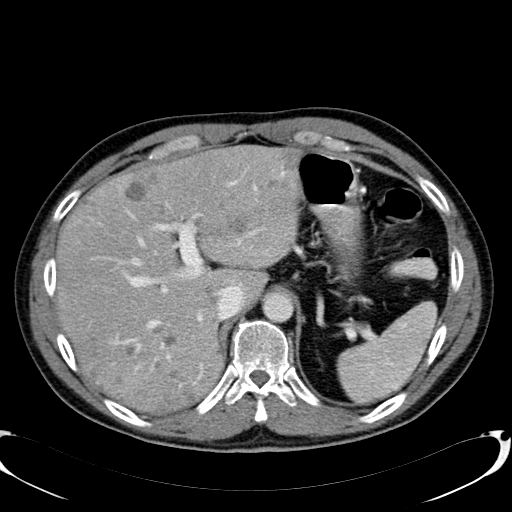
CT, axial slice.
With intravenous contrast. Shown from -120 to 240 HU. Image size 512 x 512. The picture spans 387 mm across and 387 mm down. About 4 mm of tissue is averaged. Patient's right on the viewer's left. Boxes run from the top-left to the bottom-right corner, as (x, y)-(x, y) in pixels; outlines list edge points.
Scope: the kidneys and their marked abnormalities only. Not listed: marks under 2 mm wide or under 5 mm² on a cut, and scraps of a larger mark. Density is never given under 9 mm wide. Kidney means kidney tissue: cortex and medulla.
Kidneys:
No kidney is on this slice, which lies less than 3 cm above the level of the kidney.